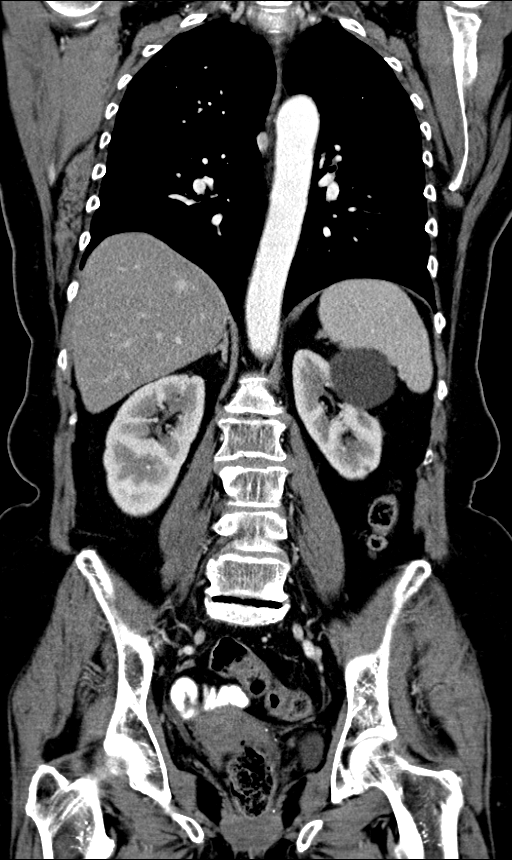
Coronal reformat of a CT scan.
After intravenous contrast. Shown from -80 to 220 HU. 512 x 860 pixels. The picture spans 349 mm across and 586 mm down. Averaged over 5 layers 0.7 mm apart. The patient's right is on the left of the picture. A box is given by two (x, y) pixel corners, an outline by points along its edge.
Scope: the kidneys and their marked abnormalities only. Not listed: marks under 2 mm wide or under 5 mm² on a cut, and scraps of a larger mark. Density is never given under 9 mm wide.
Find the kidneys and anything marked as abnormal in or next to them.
The right renal parenchyma is at (102, 371)-(207, 518). Left kidney tissue: outline (301, 349) (308, 349) (321, 358) (327, 361) (331, 361) (329, 369) (329, 376) (331, 384) (325, 385) (323, 387) (324, 392) (322, 394) (326, 414) (331, 420) (337, 421) (340, 419) (342, 402) (345, 402) (359, 409) (367, 409) (367, 412) (373, 417) (375, 417) (380, 424) (382, 432) (380, 462) (376, 469) (362, 478) (347, 479) (342, 476) (331, 465) (323, 454) (311, 437) (299, 416) (295, 404) (292, 366) (294, 357).
46 x 42 mm lesion of the left kidney, lateral part, outline (365, 347) (374, 349) (386, 360) (392, 368) (396, 377) (396, 383) (393, 391) (384, 403) (371, 408) (358, 409) (352, 405) (345, 403) (331, 387) (329, 378) (329, 367) (334, 357) (339, 352) (345, 349) (358, 349); average density 5 HU, near water density. Left renal lesion, at (363, 466)-(371, 472); only its edge is cut here.